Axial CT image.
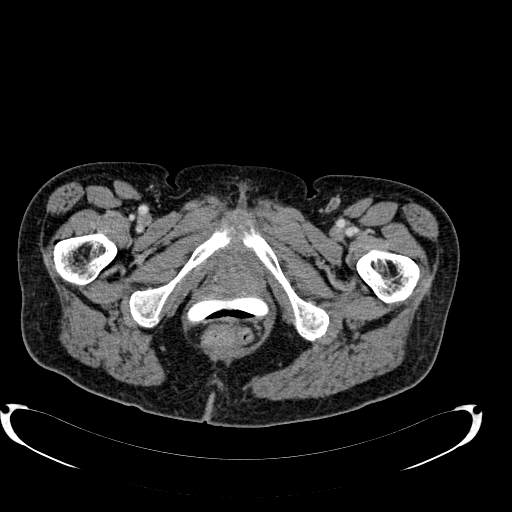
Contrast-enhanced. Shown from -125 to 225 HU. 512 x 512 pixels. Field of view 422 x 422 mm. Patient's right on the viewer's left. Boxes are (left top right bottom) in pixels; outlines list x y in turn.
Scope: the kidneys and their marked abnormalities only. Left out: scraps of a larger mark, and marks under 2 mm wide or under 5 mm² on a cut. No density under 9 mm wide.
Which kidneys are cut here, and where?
The slice lies below the level of the kidneys, by roughly 23 cm; no kidney tissue is cut.
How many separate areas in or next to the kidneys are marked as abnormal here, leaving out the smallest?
None.